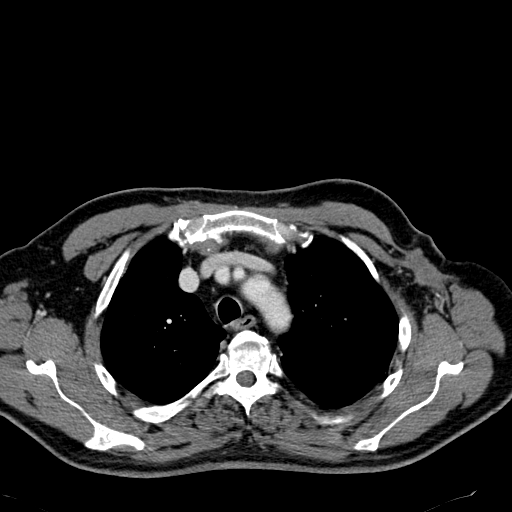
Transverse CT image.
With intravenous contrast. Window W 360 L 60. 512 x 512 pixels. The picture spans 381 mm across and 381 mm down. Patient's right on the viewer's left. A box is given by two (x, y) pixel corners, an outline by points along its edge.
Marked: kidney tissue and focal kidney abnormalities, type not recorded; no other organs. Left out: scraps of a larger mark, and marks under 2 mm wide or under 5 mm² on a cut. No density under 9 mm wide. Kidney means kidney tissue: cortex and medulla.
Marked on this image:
The slice lies above the level of the kidneys, by roughly 21 cm; no kidney tissue is cut.